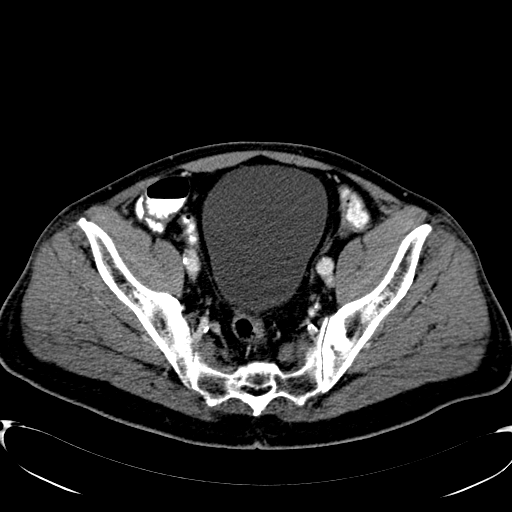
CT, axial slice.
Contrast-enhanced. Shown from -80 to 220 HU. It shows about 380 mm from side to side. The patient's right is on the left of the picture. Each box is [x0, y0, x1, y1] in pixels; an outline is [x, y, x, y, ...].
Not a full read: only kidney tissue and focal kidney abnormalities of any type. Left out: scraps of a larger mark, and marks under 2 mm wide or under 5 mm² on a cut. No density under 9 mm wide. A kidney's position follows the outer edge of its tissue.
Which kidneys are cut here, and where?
No kidney is on this slice, which lies roughly 12 cm below the level of the kidney.
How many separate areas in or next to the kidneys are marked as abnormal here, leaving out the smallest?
None.